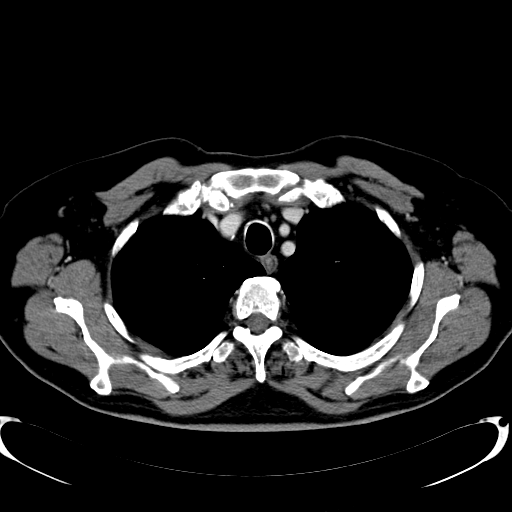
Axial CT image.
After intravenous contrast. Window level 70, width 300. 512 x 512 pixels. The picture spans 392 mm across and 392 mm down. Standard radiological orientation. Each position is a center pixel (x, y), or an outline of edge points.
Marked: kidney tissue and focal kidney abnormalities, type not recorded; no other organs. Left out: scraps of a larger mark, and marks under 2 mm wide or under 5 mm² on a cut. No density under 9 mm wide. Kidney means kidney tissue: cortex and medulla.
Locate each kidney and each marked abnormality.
This slice is roughly 23 cm above the level of the kidneys and shows no kidney.